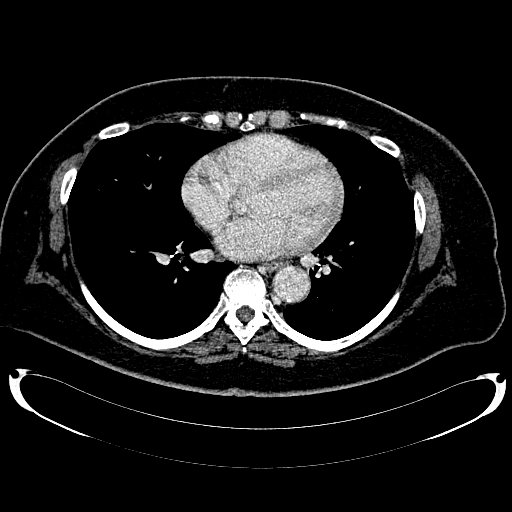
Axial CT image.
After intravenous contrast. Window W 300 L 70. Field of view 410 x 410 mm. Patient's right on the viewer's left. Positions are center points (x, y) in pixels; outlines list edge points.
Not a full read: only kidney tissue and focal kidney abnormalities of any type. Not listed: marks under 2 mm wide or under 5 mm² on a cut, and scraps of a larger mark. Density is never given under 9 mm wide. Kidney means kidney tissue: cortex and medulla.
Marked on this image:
No kidney is on this slice, which lies about 15 cm above the level of the kidney.